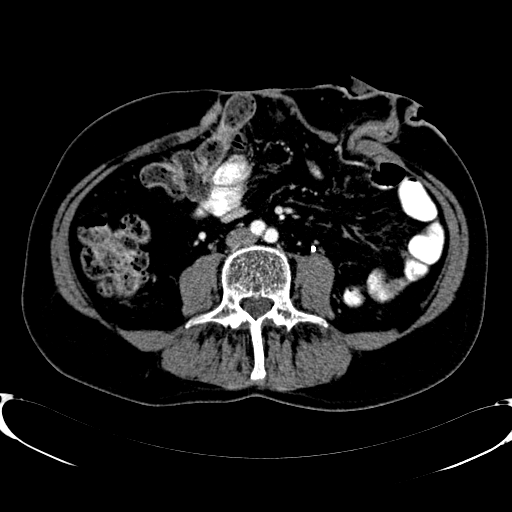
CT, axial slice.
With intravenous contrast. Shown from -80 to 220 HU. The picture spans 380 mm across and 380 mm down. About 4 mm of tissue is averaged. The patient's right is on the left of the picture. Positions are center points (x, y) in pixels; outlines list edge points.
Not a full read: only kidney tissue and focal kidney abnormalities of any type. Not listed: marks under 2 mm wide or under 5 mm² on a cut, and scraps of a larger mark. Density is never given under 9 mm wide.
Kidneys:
The slice lies below the level of the kidneys, by less than 3 cm; no kidney tissue is cut.